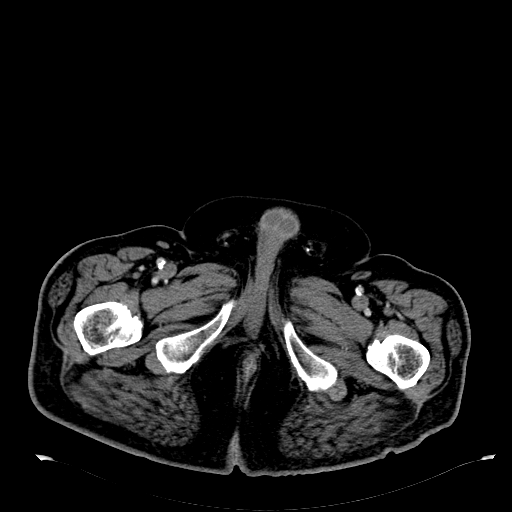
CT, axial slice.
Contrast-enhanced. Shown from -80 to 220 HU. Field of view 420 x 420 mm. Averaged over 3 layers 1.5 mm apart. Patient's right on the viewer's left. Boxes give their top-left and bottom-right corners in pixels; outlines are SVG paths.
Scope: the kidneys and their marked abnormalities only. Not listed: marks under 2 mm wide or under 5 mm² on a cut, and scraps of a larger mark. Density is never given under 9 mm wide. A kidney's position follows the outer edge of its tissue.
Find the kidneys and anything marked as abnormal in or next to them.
This slice is roughly 26 cm below the level of the kidneys and shows no kidney.